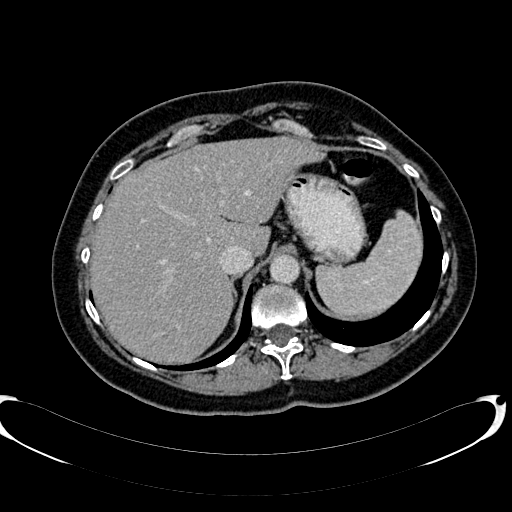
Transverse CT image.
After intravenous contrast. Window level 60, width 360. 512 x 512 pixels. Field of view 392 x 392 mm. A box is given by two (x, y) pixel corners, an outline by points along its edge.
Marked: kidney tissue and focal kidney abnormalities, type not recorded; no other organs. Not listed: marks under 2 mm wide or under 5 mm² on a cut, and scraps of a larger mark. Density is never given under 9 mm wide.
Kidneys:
This slice is less than 3 cm above the level of the kidneys and shows no kidney.